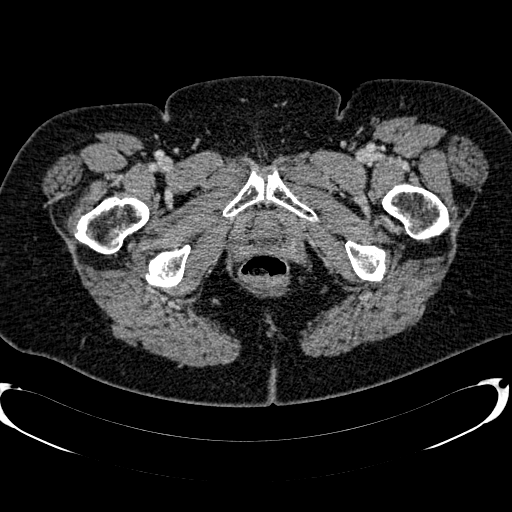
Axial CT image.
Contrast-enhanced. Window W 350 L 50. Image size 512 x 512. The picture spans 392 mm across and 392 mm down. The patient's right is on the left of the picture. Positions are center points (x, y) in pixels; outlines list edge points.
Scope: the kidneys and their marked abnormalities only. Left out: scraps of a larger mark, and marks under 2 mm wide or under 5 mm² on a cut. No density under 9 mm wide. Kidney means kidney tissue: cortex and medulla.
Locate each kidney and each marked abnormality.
No kidney is on this slice, which lies roughly 19 cm below the level of the kidneys.